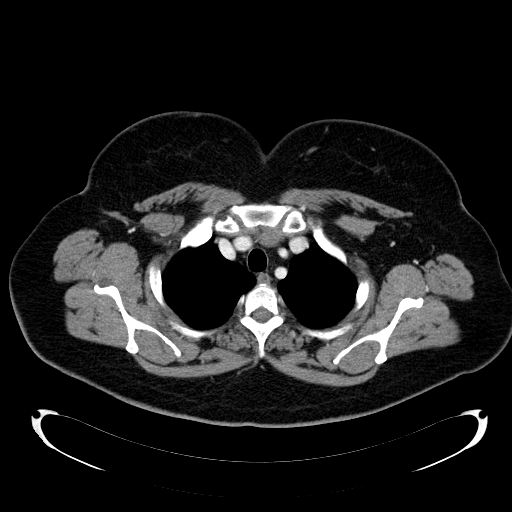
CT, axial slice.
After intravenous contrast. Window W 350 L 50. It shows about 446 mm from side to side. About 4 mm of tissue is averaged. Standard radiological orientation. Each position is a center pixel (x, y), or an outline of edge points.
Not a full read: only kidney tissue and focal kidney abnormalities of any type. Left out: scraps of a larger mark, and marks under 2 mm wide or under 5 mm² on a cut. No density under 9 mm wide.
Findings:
The slice lies above the level of the kidneys, by roughly 23 cm; no kidney tissue is cut.